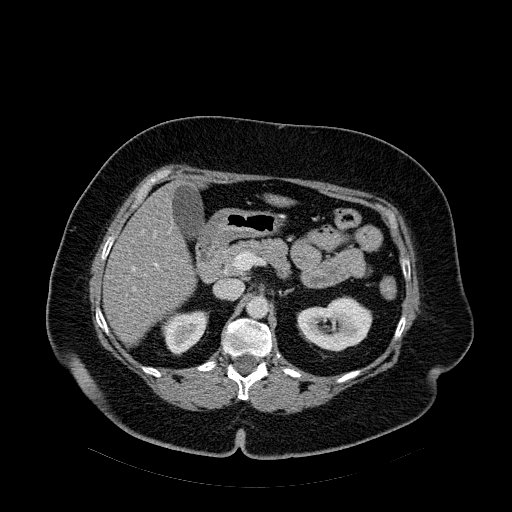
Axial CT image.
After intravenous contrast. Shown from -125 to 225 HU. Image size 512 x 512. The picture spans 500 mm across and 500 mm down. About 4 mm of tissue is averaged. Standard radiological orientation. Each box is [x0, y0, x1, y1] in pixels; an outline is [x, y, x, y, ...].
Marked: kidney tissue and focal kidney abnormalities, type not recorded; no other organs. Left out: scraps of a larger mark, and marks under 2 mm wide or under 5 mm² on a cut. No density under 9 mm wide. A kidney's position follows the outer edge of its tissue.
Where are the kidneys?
Right kidney tissue: outline [198, 313, 203, 314, 206, 319, 206, 327, 204, 333, 187, 350, 181, 353, 172, 352, 167, 343, 165, 334, 165, 328, 170, 320, 177, 316, 192, 315], at the level of its upper pole. Left kidney tissue: outline [338, 299, 349, 299, 356, 302, 368, 312, 372, 323, 366, 336, 359, 343, 339, 351, 327, 350, 310, 342, 305, 338, 298, 324, 298, 316, 301, 312, 311, 308, 326, 308, 331, 302].
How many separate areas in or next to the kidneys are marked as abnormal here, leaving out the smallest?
None.
No focal abnormality is recorded in either kidney on this cut.